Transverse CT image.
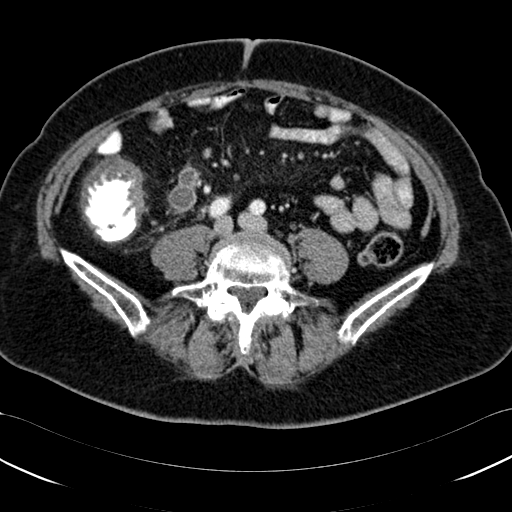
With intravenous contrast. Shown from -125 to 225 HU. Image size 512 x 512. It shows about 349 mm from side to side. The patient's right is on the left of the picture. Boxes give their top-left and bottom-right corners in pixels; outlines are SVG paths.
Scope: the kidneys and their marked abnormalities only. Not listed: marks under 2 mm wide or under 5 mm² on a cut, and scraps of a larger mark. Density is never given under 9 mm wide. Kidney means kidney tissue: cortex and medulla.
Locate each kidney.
The slice lies below the level of the kidneys, by roughly 3 cm; no kidney tissue is cut.
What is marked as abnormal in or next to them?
None.